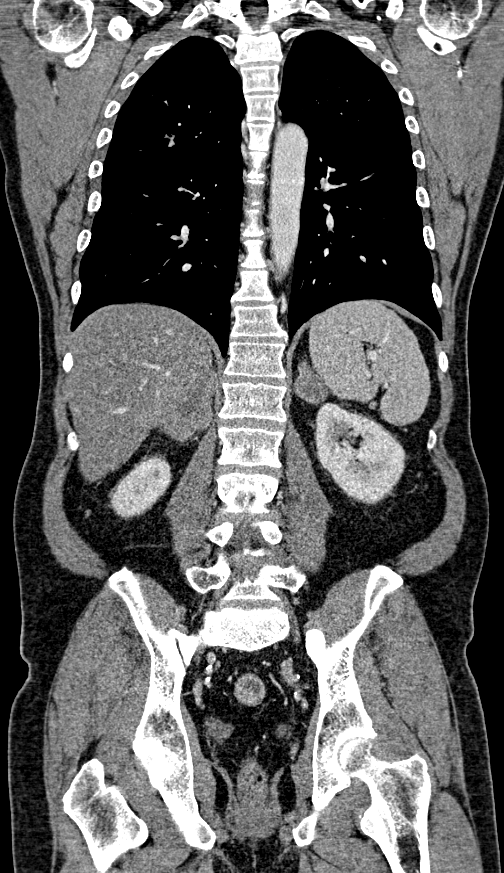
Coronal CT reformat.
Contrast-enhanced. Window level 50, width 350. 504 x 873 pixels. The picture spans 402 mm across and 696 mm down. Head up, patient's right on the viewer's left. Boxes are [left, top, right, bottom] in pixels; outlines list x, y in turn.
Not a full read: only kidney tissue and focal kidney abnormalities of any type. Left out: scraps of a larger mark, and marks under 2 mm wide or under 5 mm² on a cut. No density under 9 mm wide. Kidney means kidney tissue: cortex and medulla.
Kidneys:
The right renal parenchyma is at [111, 457, 172, 518]. Left kidney [314, 401, 407, 504].
No abnormality is recorded in either kidney on this cut.